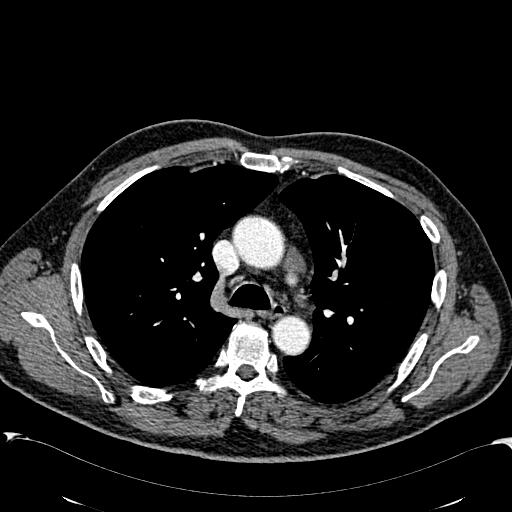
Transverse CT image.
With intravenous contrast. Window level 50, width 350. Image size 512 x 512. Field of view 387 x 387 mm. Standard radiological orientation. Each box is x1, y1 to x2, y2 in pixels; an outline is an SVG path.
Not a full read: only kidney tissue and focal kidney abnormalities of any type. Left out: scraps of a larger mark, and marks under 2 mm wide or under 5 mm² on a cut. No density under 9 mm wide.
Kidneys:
No kidney is on this slice, which lies roughly 16 cm above the level of the kidneys.